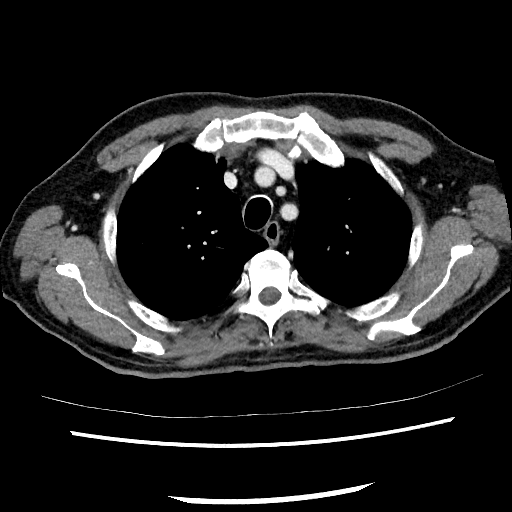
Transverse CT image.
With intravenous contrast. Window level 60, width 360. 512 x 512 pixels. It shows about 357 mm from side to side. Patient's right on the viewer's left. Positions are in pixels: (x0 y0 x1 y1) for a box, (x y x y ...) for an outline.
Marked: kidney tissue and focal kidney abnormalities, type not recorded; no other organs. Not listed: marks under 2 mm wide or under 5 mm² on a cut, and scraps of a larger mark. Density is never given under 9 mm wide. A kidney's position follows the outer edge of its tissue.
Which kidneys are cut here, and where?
The slice lies above the level of the kidneys, by about 20 cm; no kidney tissue is cut.
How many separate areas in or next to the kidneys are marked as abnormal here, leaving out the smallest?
None.